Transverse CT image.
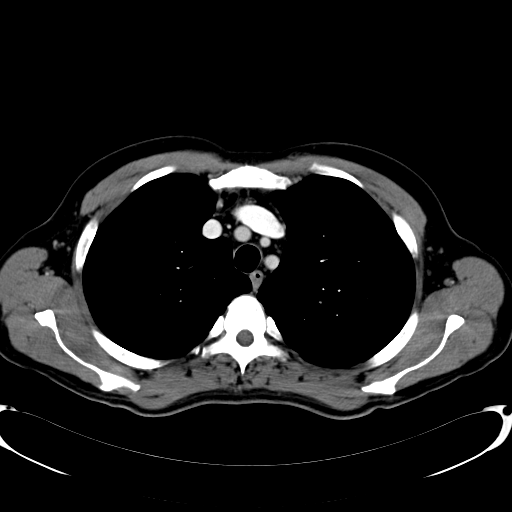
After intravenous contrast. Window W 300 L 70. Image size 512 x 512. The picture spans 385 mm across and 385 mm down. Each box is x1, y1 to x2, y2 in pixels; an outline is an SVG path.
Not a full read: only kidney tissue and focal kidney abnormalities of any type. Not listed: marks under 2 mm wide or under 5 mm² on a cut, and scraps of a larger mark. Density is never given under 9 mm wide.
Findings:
No kidney is on this slice, which lies about 25 cm above the level of the kidneys.